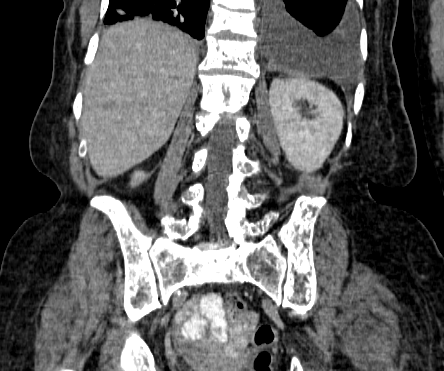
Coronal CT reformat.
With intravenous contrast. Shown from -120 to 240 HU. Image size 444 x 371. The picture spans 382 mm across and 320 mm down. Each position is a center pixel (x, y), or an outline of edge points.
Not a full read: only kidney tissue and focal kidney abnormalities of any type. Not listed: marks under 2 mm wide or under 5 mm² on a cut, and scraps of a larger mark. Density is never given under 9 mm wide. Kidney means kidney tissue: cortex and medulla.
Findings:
Right kidney tissue: outline (135, 171) (145, 172) (147, 174) (149, 174) (149, 177) (146, 179) (146, 181) (144, 181) (139, 185) (135, 185) (131, 181) (133, 178) (133, 173). Left kidney tissue: outline (275, 78) (280, 78) (282, 80) (285, 78) (305, 78) (307, 80) (314, 80) (319, 84) (327, 87) (336, 94) (342, 103) (344, 118) (341, 134) (329, 157) (324, 164) (315, 171) (298, 171) (294, 169) (282, 150) (280, 140) (275, 129) (269, 99) (271, 84).
Left renal abnormality, medial upper pole, at center (282, 78).
No abnormality is recorded in the right kidney on this cut.